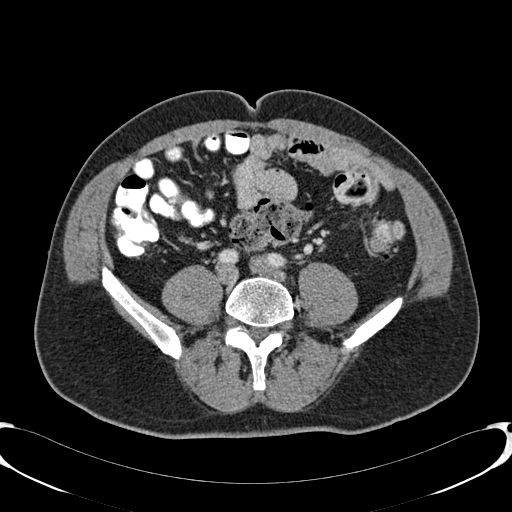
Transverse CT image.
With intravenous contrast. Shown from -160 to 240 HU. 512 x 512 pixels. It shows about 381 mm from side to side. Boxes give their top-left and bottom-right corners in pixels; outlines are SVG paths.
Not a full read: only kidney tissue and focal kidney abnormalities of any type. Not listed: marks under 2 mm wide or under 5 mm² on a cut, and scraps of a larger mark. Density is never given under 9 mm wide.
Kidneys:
The slice lies below the level of the kidneys, by about 5 cm; no kidney tissue is cut.